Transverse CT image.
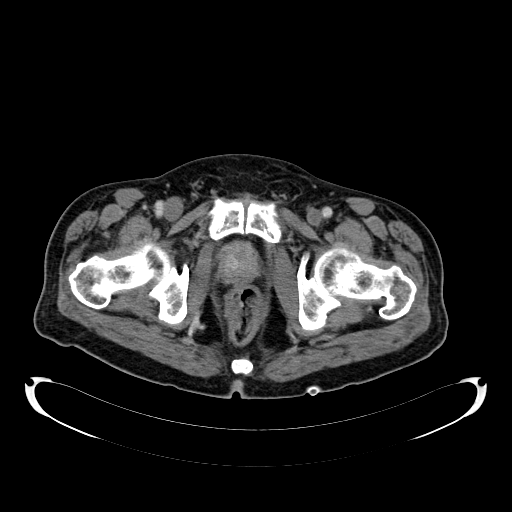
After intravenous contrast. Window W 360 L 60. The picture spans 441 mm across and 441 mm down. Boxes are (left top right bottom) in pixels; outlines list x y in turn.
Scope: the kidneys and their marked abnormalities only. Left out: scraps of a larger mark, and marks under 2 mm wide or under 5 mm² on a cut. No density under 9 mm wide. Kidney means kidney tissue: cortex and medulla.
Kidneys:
The slice lies below the level of the kidneys, by roughly 14 cm; no kidney tissue is cut.